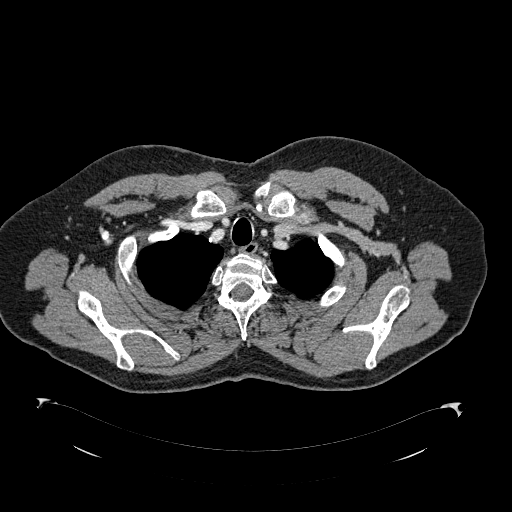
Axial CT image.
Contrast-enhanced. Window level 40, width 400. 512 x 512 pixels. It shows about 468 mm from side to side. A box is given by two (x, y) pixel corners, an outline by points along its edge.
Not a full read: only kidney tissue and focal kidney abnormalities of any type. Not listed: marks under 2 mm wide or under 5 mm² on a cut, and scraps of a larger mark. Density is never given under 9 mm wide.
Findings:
No kidney is on this slice, which lies about 24 cm above the level of the kidneys.